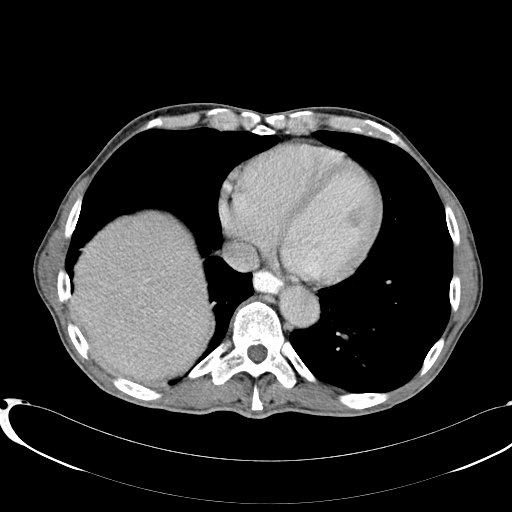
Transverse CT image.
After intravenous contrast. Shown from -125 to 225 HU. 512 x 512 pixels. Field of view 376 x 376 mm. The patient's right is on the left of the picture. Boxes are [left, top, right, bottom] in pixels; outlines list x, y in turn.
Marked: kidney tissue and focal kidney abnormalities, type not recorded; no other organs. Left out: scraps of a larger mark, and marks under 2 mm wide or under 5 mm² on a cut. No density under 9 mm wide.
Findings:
No kidney is on this slice, which lies roughly 6 cm above the level of the kidneys.